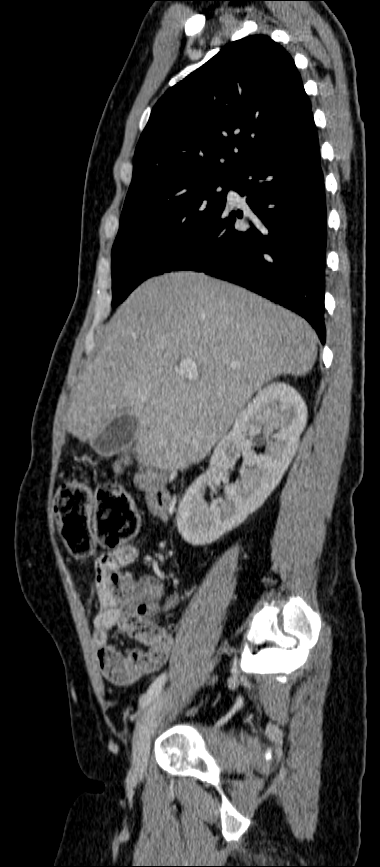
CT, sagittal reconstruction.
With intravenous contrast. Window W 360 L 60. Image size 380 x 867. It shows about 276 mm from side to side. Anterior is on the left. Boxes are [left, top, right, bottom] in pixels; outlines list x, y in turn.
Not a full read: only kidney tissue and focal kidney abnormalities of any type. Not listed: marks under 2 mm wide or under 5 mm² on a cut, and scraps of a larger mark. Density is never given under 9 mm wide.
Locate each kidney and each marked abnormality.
The right renal parenchyma is at [175, 380, 310, 547].
The right kidney shows no marked lesion here.